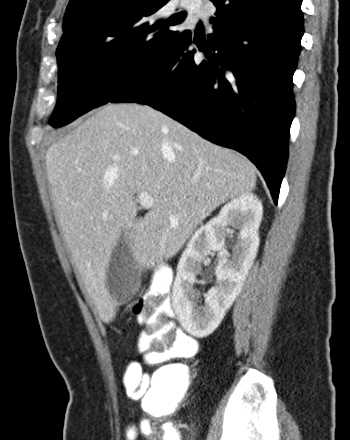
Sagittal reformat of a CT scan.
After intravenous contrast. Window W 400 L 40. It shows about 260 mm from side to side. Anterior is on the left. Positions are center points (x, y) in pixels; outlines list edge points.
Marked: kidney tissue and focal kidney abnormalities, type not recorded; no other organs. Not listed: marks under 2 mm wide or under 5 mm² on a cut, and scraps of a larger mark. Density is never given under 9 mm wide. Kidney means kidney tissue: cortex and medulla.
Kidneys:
Right kidney tissue: outline (245, 194) (253, 196) (259, 202) (261, 202) (263, 206) (263, 213) (258, 227) (258, 250) (256, 256) (253, 261) (253, 264) (249, 269) (244, 284) (233, 303) (225, 312) (224, 320) (211, 334) (204, 337) (195, 337) (184, 329) (173, 306) (173, 284) (176, 279) (178, 266) (182, 254) (189, 245) (194, 234) (199, 229) (211, 219) (216, 217) (229, 203).
No focal lesion is recorded in the right kidney on this cut.